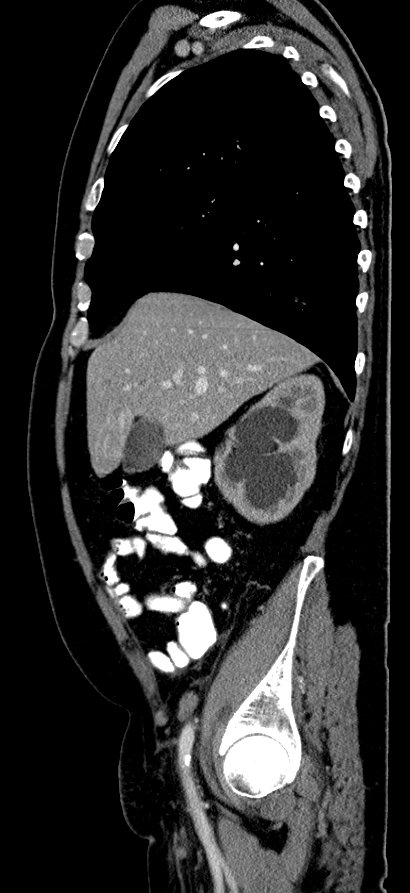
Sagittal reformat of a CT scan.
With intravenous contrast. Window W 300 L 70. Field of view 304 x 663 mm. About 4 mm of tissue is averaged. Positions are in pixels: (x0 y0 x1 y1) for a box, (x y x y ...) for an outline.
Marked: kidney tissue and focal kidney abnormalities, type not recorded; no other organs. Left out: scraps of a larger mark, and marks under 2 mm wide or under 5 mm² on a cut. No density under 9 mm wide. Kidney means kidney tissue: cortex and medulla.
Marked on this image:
The right renal parenchyma is at (213 373 328 526).
No focal abnormality is marked in the right kidney on this image.